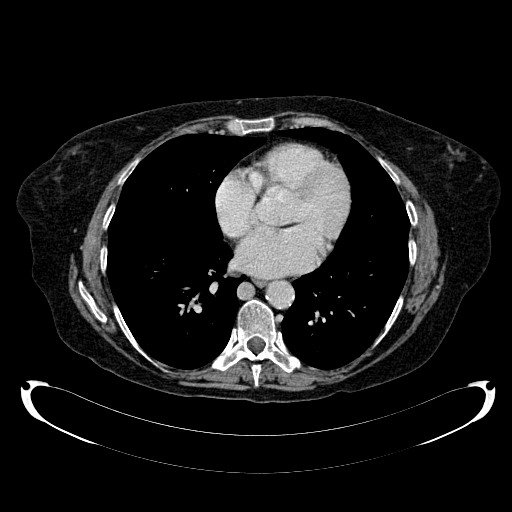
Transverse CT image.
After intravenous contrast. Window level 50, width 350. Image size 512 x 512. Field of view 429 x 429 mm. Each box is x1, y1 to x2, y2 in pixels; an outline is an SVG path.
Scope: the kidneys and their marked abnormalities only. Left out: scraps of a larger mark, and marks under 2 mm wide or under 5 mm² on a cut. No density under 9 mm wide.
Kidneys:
No kidney is on this slice, which lies roughly 9 cm above the level of the kidney.